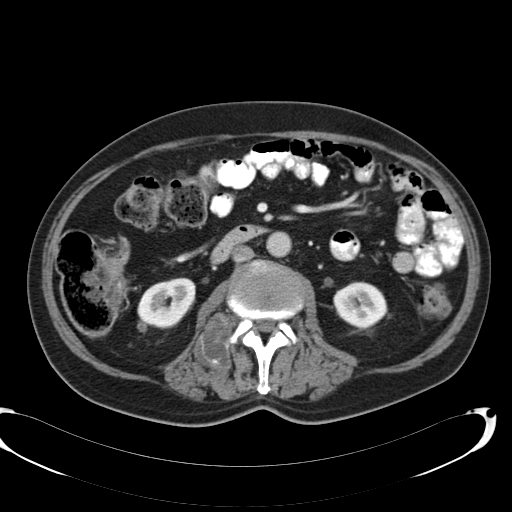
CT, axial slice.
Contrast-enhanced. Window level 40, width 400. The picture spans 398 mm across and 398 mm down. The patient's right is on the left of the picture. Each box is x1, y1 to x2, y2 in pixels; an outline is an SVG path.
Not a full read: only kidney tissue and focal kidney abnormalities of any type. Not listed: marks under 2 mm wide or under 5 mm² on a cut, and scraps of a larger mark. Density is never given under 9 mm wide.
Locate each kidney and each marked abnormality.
The right renal parenchyma is at x1=136 y1=276 x2=197 y2=330, cut through its lower pole. Left kidney tissue: x1=332 y1=280 x2=389 y2=330, cut through its lower pole.
- 9 x 7 mm lesion of the right kidney, posterolateral part, at x1=136 y1=319 x2=147 y2=332.
No lesion is recorded in the left kidney on this cut.